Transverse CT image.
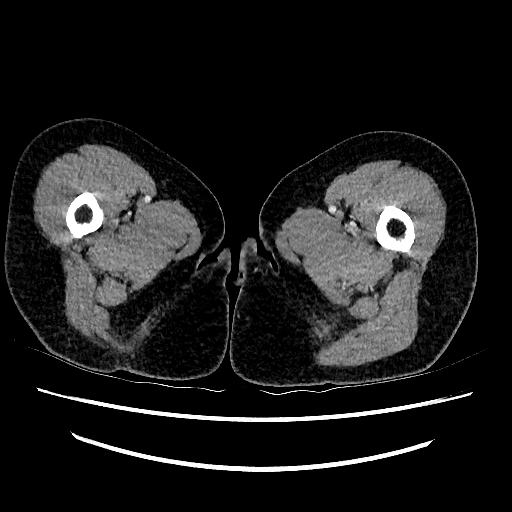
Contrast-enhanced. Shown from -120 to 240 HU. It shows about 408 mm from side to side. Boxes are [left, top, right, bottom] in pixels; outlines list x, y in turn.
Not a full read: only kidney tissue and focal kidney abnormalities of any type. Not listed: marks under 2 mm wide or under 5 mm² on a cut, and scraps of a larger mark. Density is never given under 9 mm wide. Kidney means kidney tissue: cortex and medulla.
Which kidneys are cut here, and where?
This slice is roughly 28 cm below the level of the kidneys and shows no kidney.
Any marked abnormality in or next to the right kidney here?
No.
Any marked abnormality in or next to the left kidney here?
No.